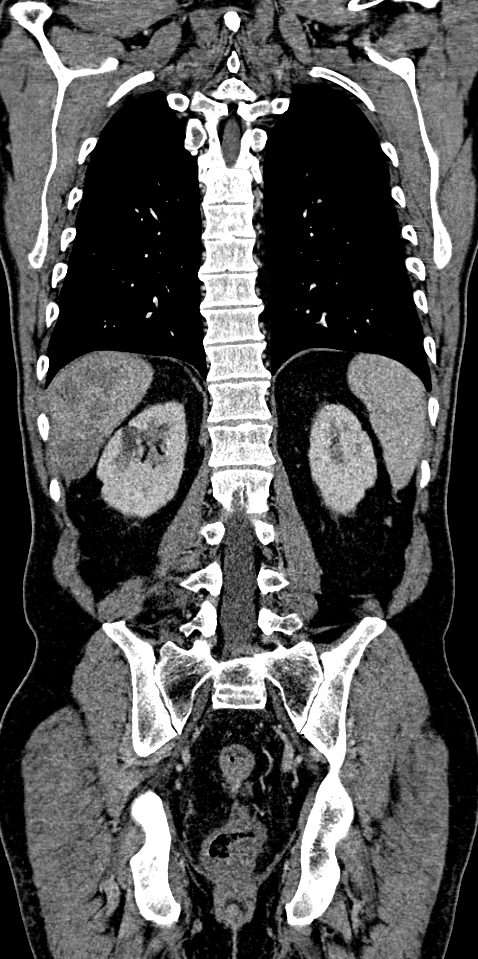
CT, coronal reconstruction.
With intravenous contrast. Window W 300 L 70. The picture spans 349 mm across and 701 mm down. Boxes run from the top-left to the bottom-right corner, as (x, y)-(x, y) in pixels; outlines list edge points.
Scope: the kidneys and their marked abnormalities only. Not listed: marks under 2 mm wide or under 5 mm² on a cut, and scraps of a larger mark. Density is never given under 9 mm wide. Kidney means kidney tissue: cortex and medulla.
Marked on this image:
Right kidney tissue: outline (166, 401) (177, 401) (182, 405) (185, 413) (186, 447) (185, 453) (183, 455) (183, 468) (181, 477) (179, 479) (177, 489) (171, 499) (151, 515) (145, 517) (137, 517) (121, 511) (110, 504) (108, 500) (105, 498) (105, 495) (103, 493) (104, 483) (97, 476) (98, 464) (103, 456) (104, 450) (108, 444) (109, 439) (113, 437) (121, 428) (124, 429) (122, 432) (122, 452) (124, 454) (131, 454) (138, 447) (136, 440) (140, 438) (141, 445) (144, 448) (156, 448) (158, 449) (157, 451) (161, 456) (164, 456) (165, 455) (163, 454) (163, 442) (160, 439) (150, 441) (148, 439) (148, 433) (145, 430) (138, 430) (134, 427) (129, 426) (129, 423) (149, 406). Left kidney tissue: outline (326, 403) (340, 404) (350, 410) (356, 416) (359, 420) (361, 428) (370, 438) (376, 461) (377, 477) (374, 485) (365, 493) (363, 498) (353, 511) (347, 513) (339, 513) (334, 511) (324, 501) (322, 493) (313, 480) (311, 464) (309, 462) (309, 448) (311, 446) (311, 431) (313, 419) (319, 411) (319, 409).
2.4 x 1.8 cm lesion of the right kidney, lateral part, at (121, 425)-(149, 455); about 15 HU inside, darker than the nearby kidney tissue (about 90 HU).
No focal abnormality is marked in the left kidney on this image.